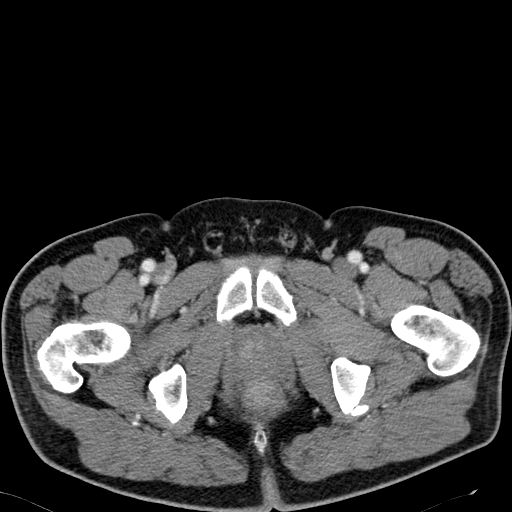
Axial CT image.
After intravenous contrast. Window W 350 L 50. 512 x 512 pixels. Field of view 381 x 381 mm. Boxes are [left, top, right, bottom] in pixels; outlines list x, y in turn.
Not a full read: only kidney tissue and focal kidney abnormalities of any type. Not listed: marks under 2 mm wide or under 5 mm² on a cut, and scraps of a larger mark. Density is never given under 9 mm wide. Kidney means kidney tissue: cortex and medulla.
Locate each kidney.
This slice is about 23 cm below the level of the kidneys and shows no kidney.
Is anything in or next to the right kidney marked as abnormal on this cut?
No.
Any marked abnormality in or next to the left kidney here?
No.